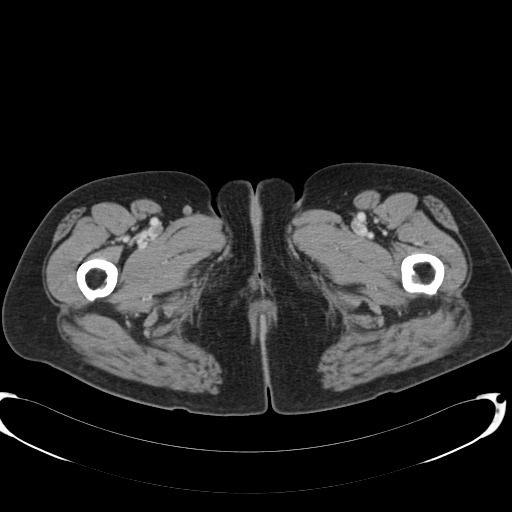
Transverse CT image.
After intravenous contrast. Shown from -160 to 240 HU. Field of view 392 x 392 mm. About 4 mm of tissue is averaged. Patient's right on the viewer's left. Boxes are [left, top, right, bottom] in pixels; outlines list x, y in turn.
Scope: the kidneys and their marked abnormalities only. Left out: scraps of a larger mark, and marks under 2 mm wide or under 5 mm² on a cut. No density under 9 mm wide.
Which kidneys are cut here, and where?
No kidney is on this slice, which lies about 24 cm below the level of the kidneys.
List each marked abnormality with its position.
None.